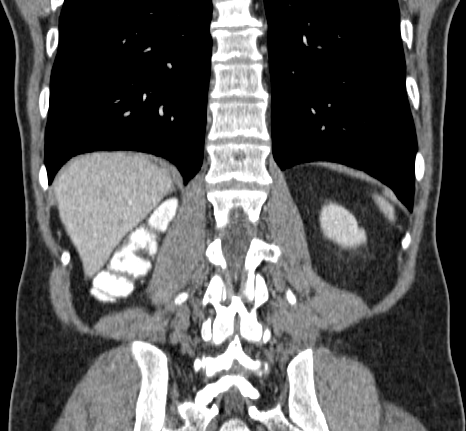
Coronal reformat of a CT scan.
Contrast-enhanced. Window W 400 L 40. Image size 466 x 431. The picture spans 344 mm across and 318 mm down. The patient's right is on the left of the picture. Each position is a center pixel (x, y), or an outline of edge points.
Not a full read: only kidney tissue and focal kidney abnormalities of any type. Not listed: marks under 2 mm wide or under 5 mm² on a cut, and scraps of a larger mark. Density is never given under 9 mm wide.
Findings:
The right kidney is not seen on this cut. Left kidney tissue: outline (334, 203) (349, 213) (353, 220) (365, 230) (368, 241) (364, 246) (361, 246) (356, 250) (346, 250) (341, 246) (337, 246) (334, 242) (329, 240) (323, 234) (323, 231) (320, 227) (323, 212) (327, 207).
No focal abnormality is marked in the left kidney on this image.